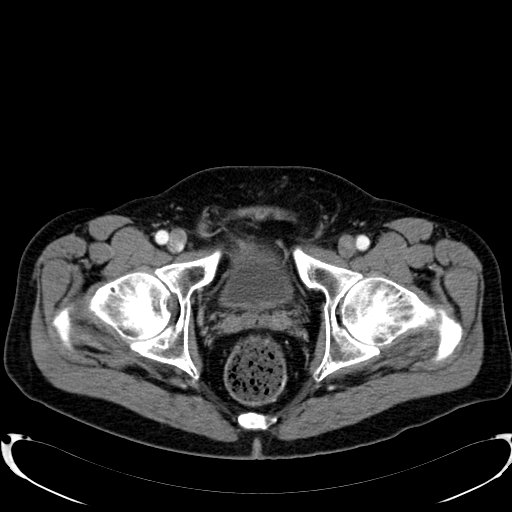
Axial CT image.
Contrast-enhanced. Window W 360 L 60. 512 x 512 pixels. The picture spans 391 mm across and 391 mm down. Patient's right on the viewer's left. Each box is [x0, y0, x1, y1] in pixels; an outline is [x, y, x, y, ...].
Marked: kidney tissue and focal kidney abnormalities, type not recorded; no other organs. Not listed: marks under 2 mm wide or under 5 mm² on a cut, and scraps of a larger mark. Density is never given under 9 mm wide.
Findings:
The slice lies below the level of the kidney, by roughly 16 cm; no kidney tissue is cut.